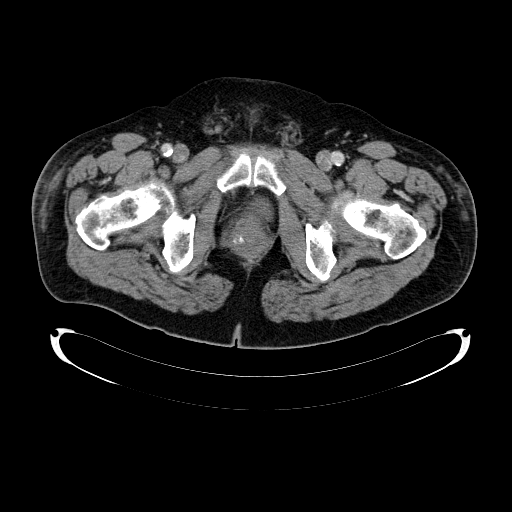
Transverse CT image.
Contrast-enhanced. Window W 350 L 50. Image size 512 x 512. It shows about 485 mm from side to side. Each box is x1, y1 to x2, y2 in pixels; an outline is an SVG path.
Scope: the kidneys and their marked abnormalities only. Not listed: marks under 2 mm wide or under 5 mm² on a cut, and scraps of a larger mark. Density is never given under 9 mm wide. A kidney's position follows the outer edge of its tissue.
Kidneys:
This slice is about 18 cm below the level of the kidneys and shows no kidney.